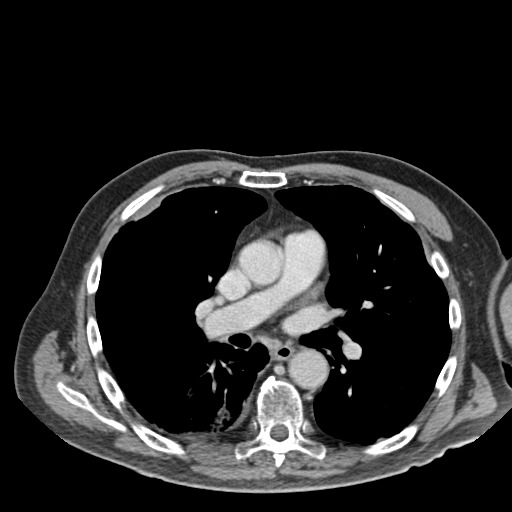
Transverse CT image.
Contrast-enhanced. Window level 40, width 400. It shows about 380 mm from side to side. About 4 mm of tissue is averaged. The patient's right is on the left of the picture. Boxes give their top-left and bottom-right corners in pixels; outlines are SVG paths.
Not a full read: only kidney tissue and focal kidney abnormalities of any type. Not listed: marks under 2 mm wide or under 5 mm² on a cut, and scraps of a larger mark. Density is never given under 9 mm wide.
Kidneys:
This slice is about 15 cm above the level of the kidney and shows no kidney.